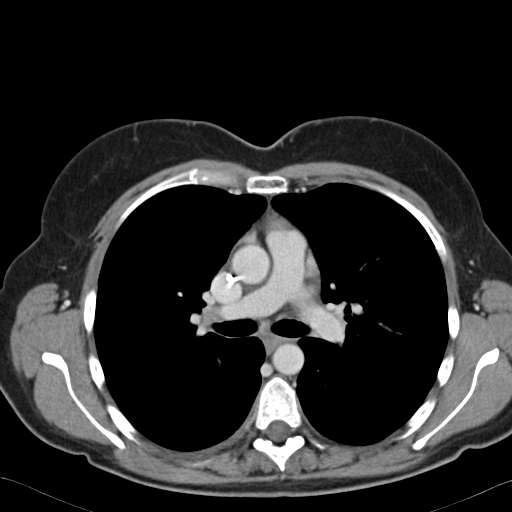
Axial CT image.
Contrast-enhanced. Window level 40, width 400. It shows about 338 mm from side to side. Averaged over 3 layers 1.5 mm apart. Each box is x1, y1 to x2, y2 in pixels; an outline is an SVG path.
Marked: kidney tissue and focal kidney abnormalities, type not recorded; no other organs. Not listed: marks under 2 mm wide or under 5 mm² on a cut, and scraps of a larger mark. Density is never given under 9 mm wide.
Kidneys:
No kidney is on this slice, which lies roughly 13 cm above the level of the kidneys.